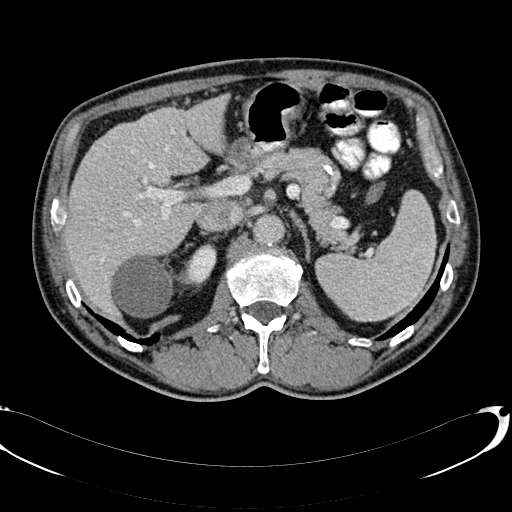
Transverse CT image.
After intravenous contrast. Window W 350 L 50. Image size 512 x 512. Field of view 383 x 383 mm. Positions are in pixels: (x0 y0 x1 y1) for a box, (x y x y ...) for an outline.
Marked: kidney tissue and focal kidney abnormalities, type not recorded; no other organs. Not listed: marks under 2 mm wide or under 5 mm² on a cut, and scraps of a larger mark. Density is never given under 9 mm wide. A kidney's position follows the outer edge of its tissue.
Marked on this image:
The right renal parenchyma is at (180 244 217 284), at the level of its upper third. The left kidney is not seen on this cut.
Abnormality of the right kidney, lateral part, 50 x 47 mm, outline (136 255 156 255 158 257 158 261 160 263 164 263 165 269 170 272 173 286 173 293 167 307 157 314 146 316 144 318 133 316 123 310 116 309 111 300 110 295 112 277 115 271 126 260); average density 30 HU.